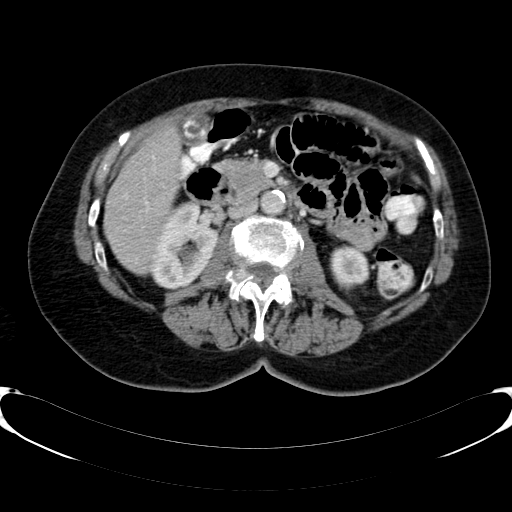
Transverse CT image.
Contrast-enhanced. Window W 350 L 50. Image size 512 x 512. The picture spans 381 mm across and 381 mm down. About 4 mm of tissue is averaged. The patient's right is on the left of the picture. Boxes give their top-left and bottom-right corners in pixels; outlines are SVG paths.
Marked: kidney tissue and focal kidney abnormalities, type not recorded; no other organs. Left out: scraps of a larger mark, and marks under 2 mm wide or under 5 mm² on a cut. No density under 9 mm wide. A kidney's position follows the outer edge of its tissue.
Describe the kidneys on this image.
Right kidney tissue: outline M186 202H195L199 205V217L196 222L198 225L213 230H217V245L213 251V256L208 261L206 268L188 285H186V287L167 289L165 287L158 286L153 279V266L156 251L159 245L160 236L163 228L176 209Z, at the level of its upper third. Left kidney tissue: outline M337 249H356L363 254L368 262V277L364 283H353L351 285H344L336 278L332 268V259Z; the slice crosses its lower third.
No focal abnormality is recorded in either kidney on this cut.